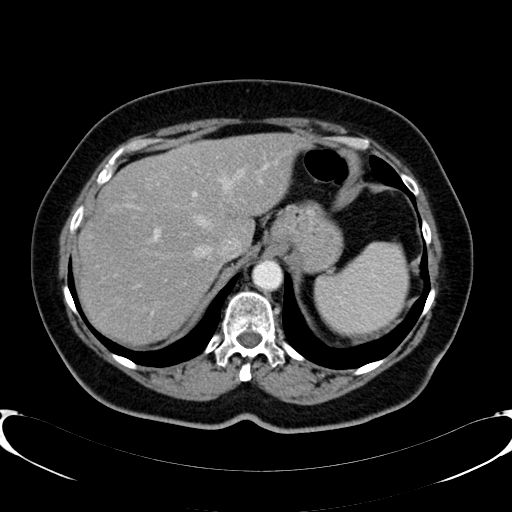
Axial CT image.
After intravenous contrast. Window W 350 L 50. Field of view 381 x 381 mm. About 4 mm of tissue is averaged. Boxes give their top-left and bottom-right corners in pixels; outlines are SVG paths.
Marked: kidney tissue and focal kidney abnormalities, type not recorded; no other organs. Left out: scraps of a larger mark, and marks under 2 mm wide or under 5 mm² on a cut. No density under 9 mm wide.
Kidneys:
No kidney is on this slice, which lies roughly 3 cm above the level of the kidneys.